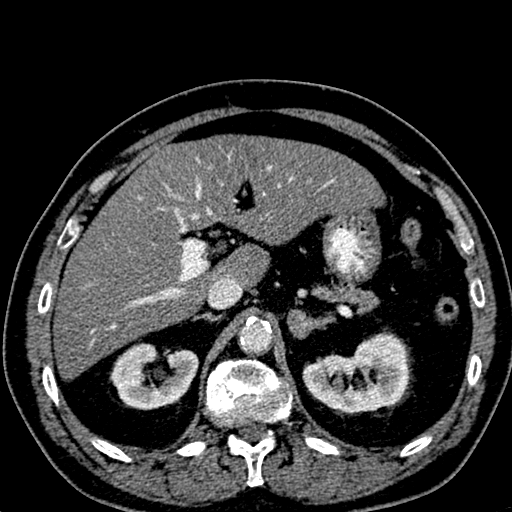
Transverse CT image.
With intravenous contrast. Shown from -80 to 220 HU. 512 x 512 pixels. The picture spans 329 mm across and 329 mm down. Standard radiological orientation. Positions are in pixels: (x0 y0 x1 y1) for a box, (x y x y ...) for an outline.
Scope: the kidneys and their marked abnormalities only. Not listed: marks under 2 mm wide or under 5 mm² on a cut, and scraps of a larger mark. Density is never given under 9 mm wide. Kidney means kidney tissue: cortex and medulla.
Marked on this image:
Right kidney tissue: outline (139 345 151 346 158 353 158 359 147 363 139 372 139 375 143 380 152 381 157 385 158 385 172 375 172 372 166 364 165 358 167 356 172 353 180 351 192 352 197 357 199 364 197 374 191 382 187 393 185 391 175 402 149 410 137 409 123 402 113 381 113 369 117 360 124 351). Left kidney tissue: outline (379 336 387 336 395 339 402 346 406 357 405 379 407 380 404 382 407 384 403 385 406 385 403 388 405 390 401 391 403 391 401 393 402 394 397 400 397 403 392 405 393 406 380 407 377 410 367 412 346 412 344 410 335 409 324 403 309 389 307 385 305 385 303 373 306 370 306 368 308 370 310 366 328 356 341 356 343 358 352 359 354 357 356 349 360 345 365 342 369 342); the slice crosses its upper pole.
No abnormality is recorded in the right kidney on this cut.